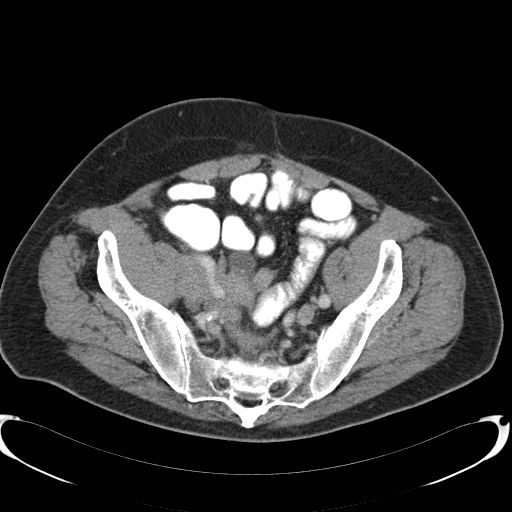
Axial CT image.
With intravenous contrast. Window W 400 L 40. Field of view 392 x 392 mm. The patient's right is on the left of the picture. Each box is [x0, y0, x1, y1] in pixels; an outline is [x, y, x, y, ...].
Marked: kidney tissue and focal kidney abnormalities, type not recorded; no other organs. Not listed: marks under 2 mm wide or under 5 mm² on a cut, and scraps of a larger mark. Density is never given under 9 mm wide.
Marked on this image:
The slice lies below the level of the kidneys, by about 9 cm; no kidney tissue is cut.